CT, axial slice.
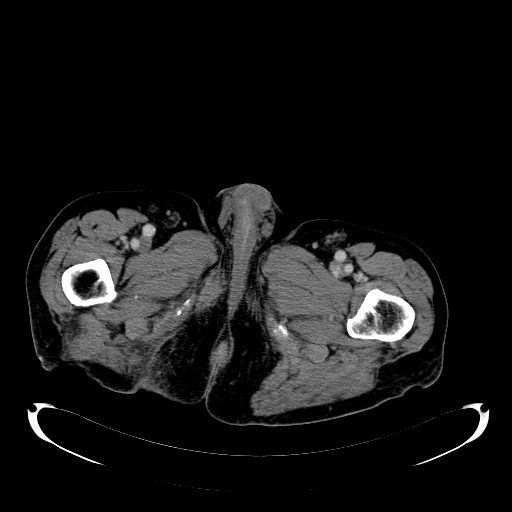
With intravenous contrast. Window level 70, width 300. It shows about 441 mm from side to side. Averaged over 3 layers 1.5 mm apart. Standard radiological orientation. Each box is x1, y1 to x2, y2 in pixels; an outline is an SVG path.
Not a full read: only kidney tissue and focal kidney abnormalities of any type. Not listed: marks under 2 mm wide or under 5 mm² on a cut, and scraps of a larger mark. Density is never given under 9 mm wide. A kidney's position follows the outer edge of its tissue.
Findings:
No kidney is on this slice, which lies roughly 20 cm below the level of the kidneys.